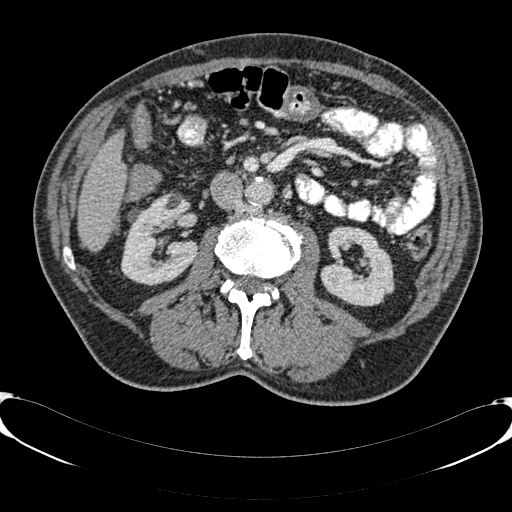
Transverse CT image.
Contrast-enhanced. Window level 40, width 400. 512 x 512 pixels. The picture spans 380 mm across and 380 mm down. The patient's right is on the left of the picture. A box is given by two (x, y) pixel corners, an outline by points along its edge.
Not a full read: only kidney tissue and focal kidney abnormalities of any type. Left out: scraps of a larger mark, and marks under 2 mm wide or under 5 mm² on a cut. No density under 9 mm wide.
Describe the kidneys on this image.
Right kidney tissue: outline (164, 194) (172, 195) (168, 200) (168, 203) (165, 206) (169, 210) (175, 209) (181, 202) (181, 197) (187, 199) (191, 205) (188, 211) (181, 211) (175, 213) (165, 220) (161, 225) (156, 225) (152, 228) (153, 234) (151, 236) (155, 240) (155, 247) (152, 252) (151, 260) (154, 262) (164, 261) (168, 256) (167, 248) (172, 243) (189, 241) (195, 242) (199, 246) (199, 254) (175, 279) (160, 285) (146, 285) (138, 283) (125, 276) (121, 269) (121, 264) (128, 235) (134, 223) (142, 212) (149, 209) (149, 206) (153, 201), cut through its interpolar region. The left renal parenchyma is at (319, 226)-(396, 308).
1.2 x 0.8 cm abnormality of the right kidney, anterolateral part, at (127, 207)-(143, 225). 1.4 x 1.0 cm abnormality of the right kidney, anterior part, at (164, 194)-(182, 211); attenuation near 5 HU, close to water in density, lower than the kidney tissue beside it (about 130 HU).
The left kidney shows no marked abnormality here.